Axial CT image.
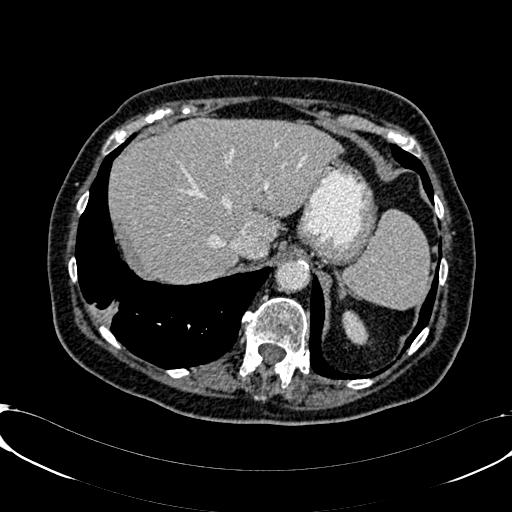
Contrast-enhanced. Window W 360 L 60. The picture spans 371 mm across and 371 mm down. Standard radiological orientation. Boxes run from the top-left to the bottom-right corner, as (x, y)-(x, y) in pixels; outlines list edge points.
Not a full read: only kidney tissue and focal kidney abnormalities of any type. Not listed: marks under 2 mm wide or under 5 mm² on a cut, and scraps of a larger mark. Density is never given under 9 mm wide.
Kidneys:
No right kidney on this image. Left kidney tissue: outline (349, 311) (357, 315) (362, 320) (367, 332) (368, 337) (367, 343) (354, 342) (346, 334) (346, 332) (344, 330) (342, 318) (344, 314), cut through its upper pole.
The left kidney shows no marked focal lesion here.